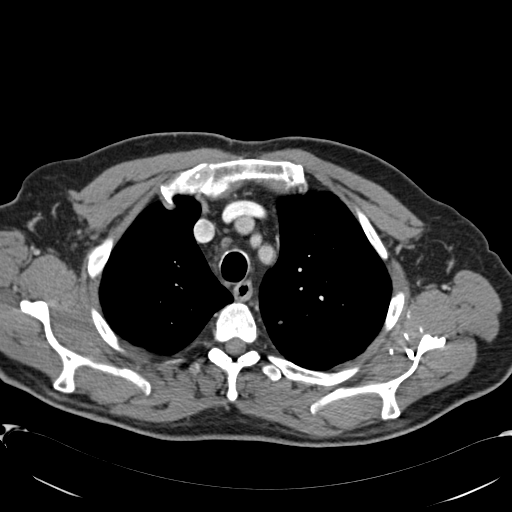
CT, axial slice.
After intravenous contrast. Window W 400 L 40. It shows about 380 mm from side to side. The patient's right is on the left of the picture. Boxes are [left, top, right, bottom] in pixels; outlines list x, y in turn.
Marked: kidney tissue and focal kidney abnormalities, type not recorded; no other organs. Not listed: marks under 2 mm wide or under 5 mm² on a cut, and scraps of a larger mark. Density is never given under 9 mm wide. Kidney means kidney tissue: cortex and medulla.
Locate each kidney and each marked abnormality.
This slice is roughly 24 cm above the level of the kidney and shows no kidney.